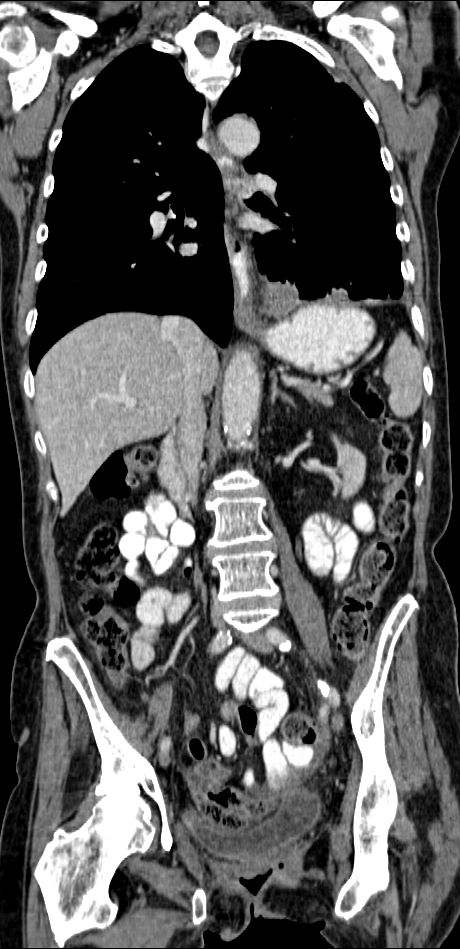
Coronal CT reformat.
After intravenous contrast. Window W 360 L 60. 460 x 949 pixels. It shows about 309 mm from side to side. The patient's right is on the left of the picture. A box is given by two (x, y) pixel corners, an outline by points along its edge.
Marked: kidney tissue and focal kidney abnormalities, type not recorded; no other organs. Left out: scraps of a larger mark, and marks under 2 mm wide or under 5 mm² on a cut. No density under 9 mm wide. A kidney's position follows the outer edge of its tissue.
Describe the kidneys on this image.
The right kidney is not seen on this cut. Left kidney tissue: outline (333, 438) (346, 440) (364, 456) (363, 458) (366, 462) (362, 486) (357, 490) (354, 496) (346, 501) (343, 501) (342, 496) (342, 479) (337, 471) (337, 452) (333, 444).